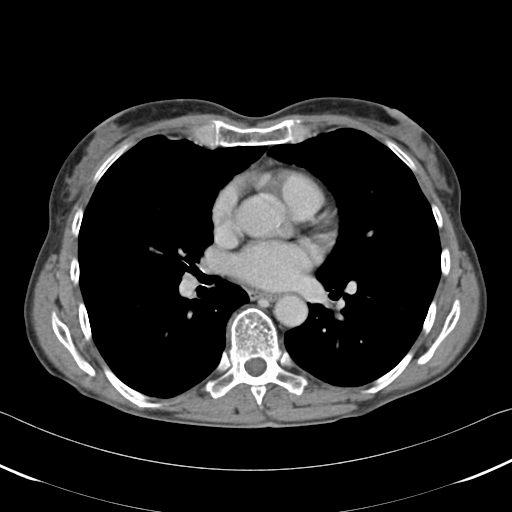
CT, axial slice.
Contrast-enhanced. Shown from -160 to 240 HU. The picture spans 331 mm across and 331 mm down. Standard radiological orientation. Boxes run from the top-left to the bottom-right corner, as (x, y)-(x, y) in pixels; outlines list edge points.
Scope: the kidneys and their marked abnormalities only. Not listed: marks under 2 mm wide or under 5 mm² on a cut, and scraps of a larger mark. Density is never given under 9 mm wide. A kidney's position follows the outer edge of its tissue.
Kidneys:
This slice is roughly 12 cm above the level of the kidneys and shows no kidney.